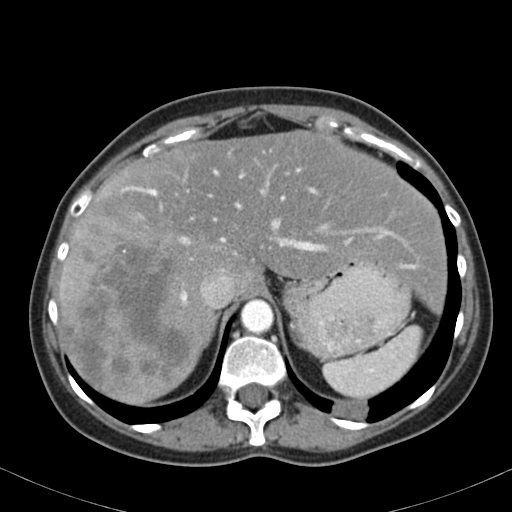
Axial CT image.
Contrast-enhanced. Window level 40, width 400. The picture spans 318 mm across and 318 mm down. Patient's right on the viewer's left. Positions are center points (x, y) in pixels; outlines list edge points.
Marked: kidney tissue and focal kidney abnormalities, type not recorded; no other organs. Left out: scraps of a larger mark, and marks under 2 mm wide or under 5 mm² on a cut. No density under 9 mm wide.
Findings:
No kidney is on this slice, which lies less than 3 cm above the level of the kidneys.